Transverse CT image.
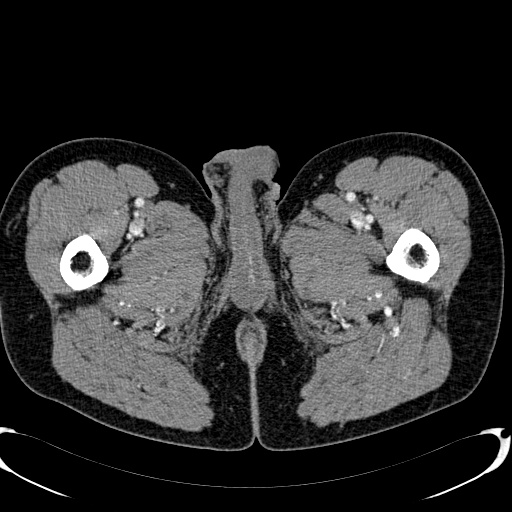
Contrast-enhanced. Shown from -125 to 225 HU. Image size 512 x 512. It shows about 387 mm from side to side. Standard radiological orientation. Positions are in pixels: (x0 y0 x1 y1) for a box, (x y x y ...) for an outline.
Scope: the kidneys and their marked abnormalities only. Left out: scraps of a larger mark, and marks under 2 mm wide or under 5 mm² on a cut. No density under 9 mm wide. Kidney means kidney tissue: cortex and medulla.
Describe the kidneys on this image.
No kidney is on this slice, which lies roughly 30 cm below the level of the kidney.